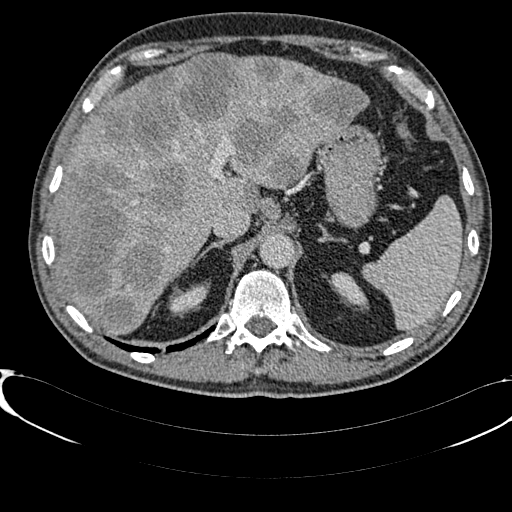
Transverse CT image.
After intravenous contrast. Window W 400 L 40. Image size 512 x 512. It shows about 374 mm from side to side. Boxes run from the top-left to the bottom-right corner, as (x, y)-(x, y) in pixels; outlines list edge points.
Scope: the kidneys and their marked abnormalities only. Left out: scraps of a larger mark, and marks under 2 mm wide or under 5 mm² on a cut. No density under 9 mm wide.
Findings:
Right kidney tissue: outline (196, 286) (204, 286) (205, 289) (207, 290) (205, 293) (205, 296) (203, 300) (199, 304) (194, 305) (193, 307) (186, 308) (183, 311) (178, 312) (172, 311) (170, 308) (172, 298) (177, 296) (179, 293) (185, 293) (188, 290) (191, 290) (193, 287), cut through its upper pole. Left kidney tissue: outline (334, 274) (349, 275) (355, 281) (357, 286) (359, 287) (361, 292) (363, 293) (364, 297) (366, 298) (366, 305) (359, 305) (353, 303) (351, 300) (349, 301) (347, 298) (341, 296) (334, 289) (333, 284) (331, 283) (331, 277), at the level of its upper pole.
No focal abnormality is marked in either kidney on this image.